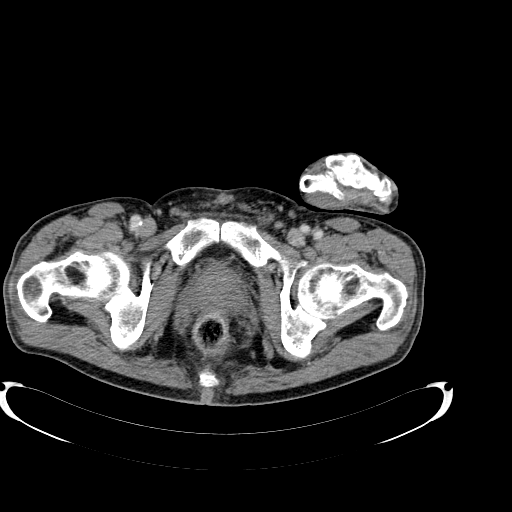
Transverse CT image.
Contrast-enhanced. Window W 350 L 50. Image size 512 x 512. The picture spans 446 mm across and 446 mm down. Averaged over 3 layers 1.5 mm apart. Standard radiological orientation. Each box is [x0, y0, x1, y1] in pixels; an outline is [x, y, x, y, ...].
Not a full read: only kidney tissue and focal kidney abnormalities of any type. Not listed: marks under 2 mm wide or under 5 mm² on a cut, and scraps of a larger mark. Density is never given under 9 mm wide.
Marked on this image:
No kidney is on this slice, which lies roughly 18 cm below the level of the kidneys.